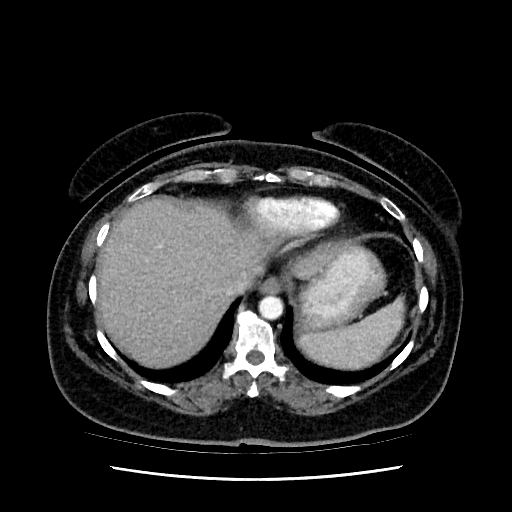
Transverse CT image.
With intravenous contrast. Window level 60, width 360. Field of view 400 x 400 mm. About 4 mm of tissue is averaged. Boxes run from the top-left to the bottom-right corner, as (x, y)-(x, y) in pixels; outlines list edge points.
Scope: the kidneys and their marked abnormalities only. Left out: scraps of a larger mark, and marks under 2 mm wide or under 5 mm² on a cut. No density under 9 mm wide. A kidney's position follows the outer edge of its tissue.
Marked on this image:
The slice lies above the level of the kidneys, by roughly 4 cm; no kidney tissue is cut.